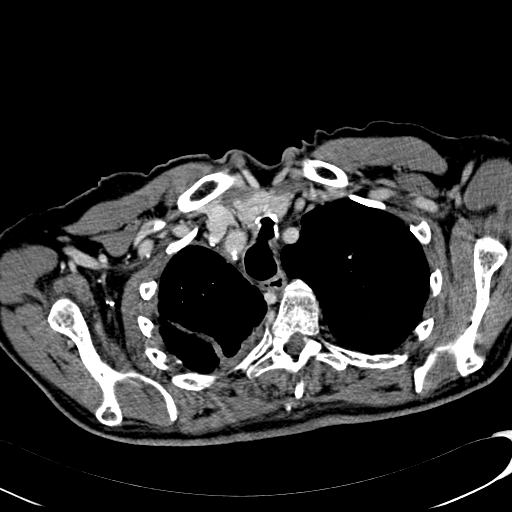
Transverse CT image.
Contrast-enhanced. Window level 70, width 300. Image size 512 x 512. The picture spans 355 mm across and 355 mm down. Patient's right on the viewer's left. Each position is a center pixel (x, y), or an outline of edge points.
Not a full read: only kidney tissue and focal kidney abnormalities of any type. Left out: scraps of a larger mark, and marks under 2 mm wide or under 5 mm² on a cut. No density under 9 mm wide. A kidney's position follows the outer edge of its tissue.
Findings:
The slice lies above the level of the kidneys, by roughly 22 cm; no kidney tissue is cut.